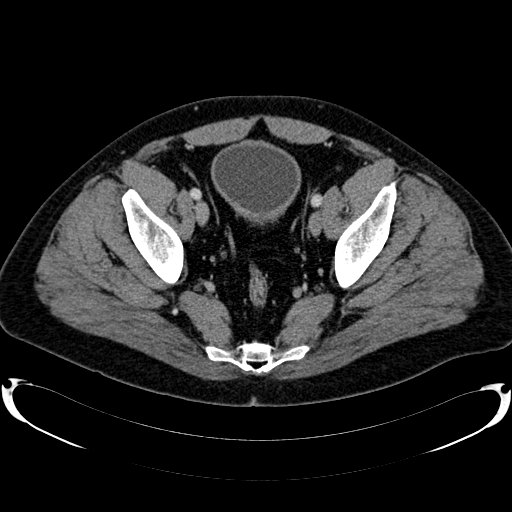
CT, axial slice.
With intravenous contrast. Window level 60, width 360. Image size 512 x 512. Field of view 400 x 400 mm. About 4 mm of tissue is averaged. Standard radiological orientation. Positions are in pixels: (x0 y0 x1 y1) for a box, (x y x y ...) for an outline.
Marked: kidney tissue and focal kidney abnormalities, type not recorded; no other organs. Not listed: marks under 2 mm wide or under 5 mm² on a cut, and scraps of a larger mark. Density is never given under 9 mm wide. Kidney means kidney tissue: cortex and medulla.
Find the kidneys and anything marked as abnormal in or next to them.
The slice lies below the level of the kidneys, by roughly 15 cm; no kidney tissue is cut.